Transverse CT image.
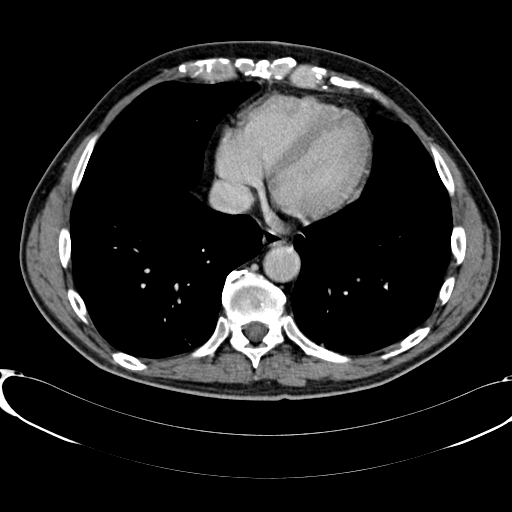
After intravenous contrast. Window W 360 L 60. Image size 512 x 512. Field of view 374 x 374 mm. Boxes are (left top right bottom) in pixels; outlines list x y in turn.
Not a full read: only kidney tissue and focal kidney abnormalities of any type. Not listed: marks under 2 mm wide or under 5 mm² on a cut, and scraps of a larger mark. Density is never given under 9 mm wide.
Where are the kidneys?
The slice lies above the level of the kidneys, by about 7 cm; no kidney tissue is cut.
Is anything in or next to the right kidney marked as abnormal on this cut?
No.
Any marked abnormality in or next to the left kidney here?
No.